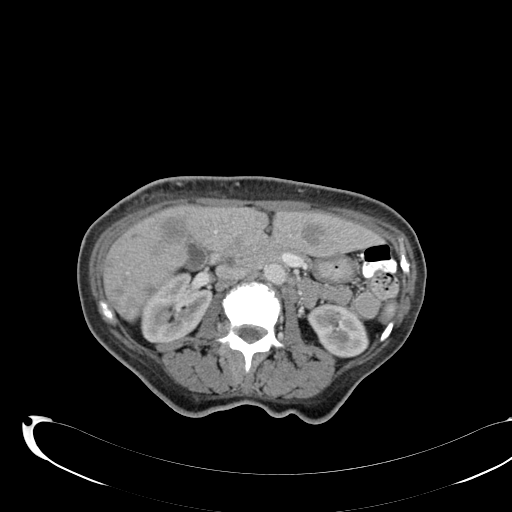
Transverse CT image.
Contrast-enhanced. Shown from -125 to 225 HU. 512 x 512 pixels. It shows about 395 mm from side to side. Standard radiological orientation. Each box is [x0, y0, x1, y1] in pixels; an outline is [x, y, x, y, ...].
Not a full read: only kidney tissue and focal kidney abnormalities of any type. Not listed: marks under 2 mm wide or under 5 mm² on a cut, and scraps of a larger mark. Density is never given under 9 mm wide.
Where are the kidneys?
Right kidney [140, 272, 214, 344]. The left renal parenchyma is at [307, 304, 369, 358]; the slice crosses its lower pole.
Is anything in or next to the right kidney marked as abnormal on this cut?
No. No abnormality is recorded in the right kidney on this cut.
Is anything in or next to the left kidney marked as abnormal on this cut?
No. No focal abnormality is marked in the left kidney on this image.